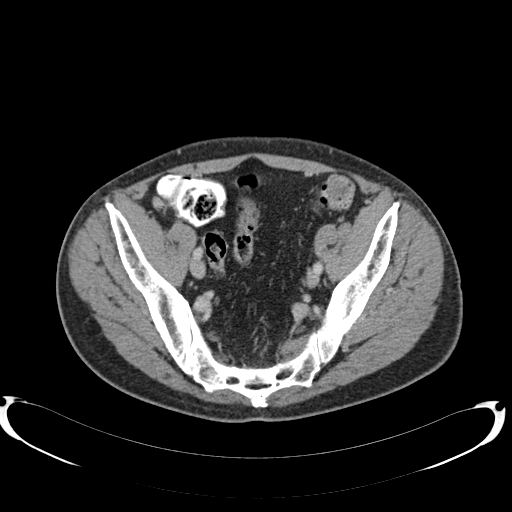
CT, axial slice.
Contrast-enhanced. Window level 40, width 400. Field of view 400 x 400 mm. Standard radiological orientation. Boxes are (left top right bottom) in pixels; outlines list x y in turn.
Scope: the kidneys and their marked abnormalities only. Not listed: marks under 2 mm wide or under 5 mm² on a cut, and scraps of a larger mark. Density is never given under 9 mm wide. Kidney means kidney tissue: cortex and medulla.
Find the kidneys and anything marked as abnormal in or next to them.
The slice lies below the level of the kidneys, by roughly 11 cm; no kidney tissue is cut.